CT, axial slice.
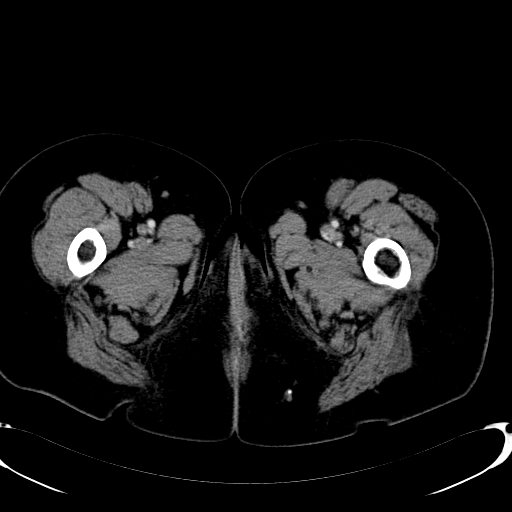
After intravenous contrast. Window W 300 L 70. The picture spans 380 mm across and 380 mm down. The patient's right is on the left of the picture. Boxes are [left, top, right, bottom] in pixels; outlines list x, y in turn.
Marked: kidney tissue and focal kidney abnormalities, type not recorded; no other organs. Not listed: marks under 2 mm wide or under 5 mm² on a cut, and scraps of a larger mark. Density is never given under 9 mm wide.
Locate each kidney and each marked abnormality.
This slice is about 24 cm below the level of the kidneys and shows no kidney.